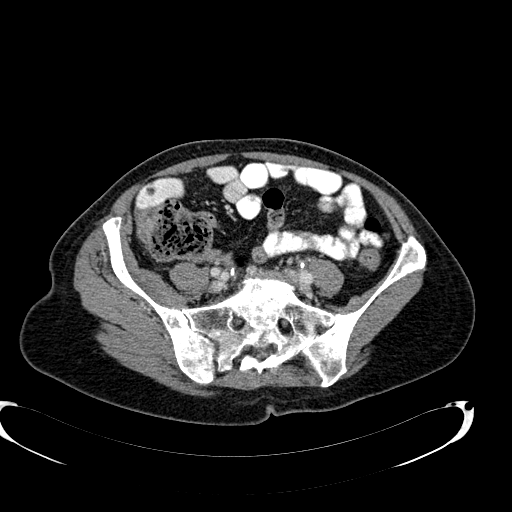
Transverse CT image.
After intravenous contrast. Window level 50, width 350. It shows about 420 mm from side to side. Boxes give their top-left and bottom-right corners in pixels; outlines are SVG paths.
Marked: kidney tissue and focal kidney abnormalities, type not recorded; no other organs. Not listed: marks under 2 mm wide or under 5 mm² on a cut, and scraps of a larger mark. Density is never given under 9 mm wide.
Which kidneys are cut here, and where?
This slice is about 8 cm below the level of the kidneys and shows no kidney.
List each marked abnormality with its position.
None.